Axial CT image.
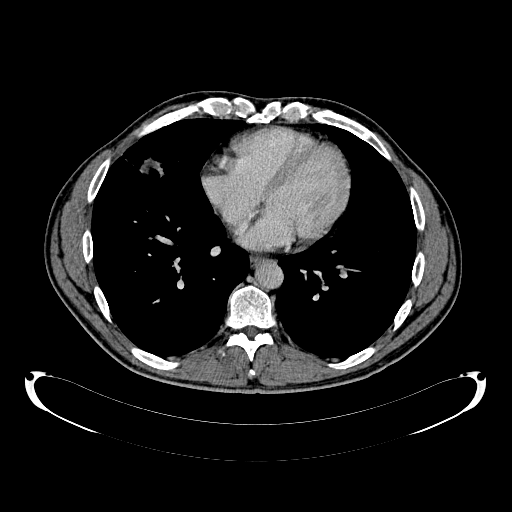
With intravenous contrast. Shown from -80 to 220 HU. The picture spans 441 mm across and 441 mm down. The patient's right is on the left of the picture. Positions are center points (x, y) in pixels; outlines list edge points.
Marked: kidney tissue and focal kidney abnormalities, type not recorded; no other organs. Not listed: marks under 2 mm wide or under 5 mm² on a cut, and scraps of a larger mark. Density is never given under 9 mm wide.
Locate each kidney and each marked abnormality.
This slice is about 10 cm above the level of the kidneys and shows no kidney.